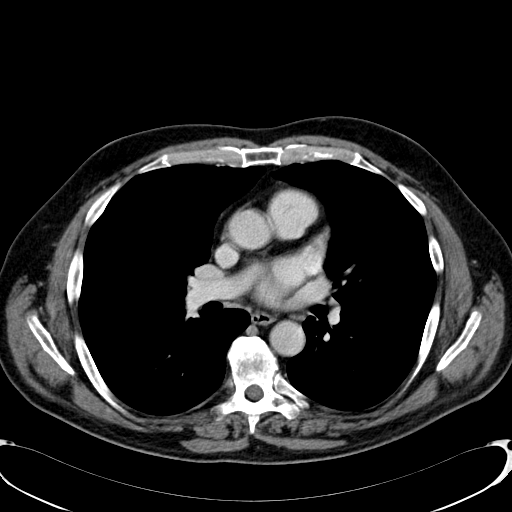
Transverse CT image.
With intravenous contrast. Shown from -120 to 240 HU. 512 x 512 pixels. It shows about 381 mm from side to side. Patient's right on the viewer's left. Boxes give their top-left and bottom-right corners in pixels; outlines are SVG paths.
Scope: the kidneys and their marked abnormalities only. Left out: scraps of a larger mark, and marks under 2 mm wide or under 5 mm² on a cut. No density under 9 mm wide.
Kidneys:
No kidney is on this slice, which lies roughly 16 cm above the level of the kidneys.